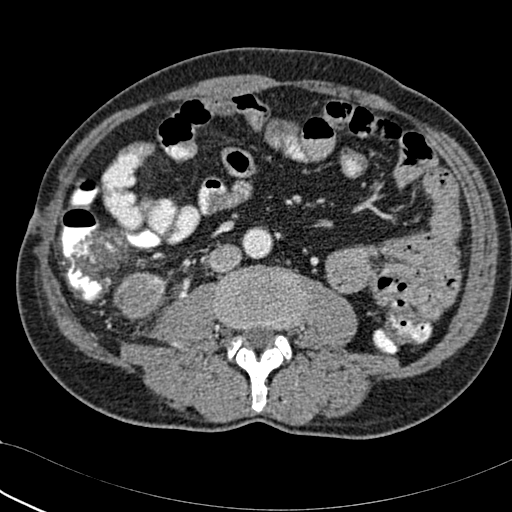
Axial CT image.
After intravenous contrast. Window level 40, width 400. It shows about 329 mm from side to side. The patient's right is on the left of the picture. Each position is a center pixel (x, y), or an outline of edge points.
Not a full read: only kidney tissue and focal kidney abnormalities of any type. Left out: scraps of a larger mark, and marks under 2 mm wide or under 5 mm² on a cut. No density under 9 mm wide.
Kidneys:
No right kidney tissue is outlined on this cut, only the lesion. The left kidney is not seen on this cut.
The right kidney has a lesion of 33 by 28 mm, at center (140, 295); average density 60 HU.